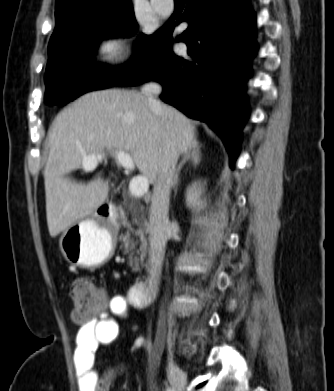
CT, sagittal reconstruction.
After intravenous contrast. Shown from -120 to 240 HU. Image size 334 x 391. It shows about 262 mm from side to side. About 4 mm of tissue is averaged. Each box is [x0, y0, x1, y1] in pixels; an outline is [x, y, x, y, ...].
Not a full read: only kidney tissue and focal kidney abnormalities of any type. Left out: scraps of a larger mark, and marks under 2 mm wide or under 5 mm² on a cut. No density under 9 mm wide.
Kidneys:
Right kidney tissue: [184, 179, 207, 210].
The right kidney shows no marked focal lesion here.